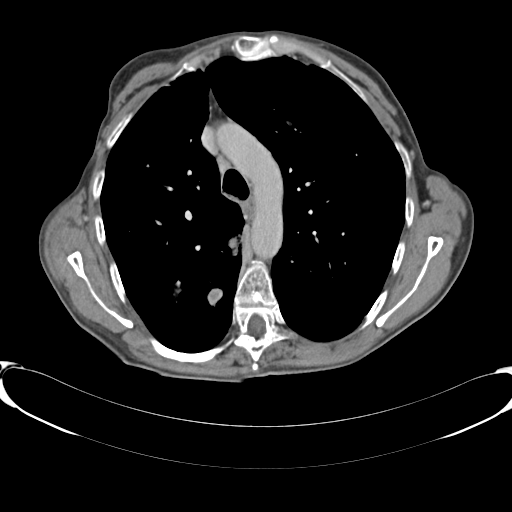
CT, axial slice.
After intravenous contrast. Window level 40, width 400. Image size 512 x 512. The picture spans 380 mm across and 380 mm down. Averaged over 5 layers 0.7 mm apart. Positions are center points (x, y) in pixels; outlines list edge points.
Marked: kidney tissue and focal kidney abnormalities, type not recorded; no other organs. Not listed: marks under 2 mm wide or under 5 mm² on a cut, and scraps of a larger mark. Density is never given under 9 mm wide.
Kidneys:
This slice is about 15 cm above the level of the kidneys and shows no kidney.